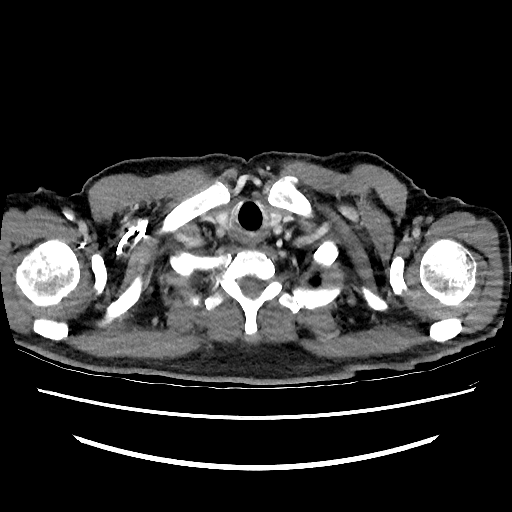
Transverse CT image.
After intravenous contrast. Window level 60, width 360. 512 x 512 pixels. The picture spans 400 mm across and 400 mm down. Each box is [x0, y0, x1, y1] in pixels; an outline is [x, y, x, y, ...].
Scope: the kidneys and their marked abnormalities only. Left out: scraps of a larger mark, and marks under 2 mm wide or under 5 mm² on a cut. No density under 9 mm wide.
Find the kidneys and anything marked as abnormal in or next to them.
This slice is roughly 24 cm above the level of the kidneys and shows no kidney.